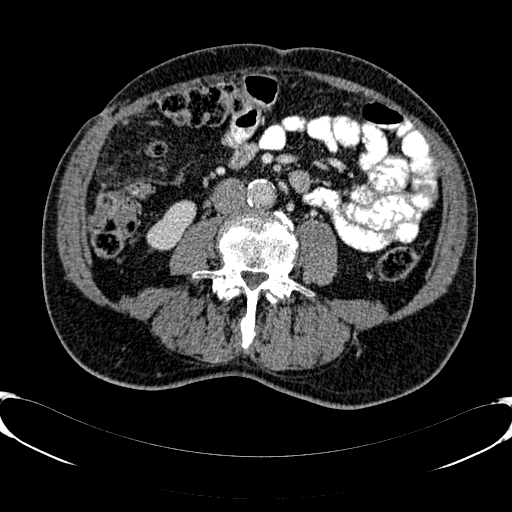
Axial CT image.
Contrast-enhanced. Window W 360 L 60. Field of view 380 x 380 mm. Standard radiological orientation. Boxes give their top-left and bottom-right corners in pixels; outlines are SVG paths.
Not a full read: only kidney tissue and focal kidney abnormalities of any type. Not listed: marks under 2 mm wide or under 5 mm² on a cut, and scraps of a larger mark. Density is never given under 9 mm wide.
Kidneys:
Right kidney tissue: x1=146 y1=199 x2=198 y2=252; the slice crosses its lower pole. The left kidney is not seen on this cut.
No abnormality is recorded in the right kidney on this cut.